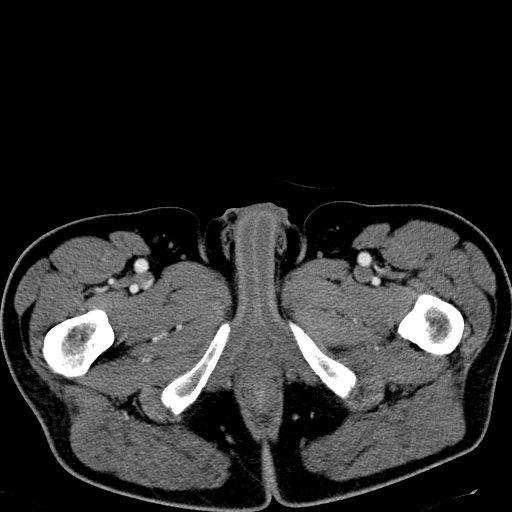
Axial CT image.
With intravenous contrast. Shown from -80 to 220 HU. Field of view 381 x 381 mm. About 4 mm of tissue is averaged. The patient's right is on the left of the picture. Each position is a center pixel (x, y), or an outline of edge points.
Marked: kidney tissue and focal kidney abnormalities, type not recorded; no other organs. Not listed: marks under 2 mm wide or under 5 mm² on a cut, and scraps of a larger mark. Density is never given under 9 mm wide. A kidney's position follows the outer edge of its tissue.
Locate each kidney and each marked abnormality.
This slice is roughly 26 cm below the level of the kidneys and shows no kidney.